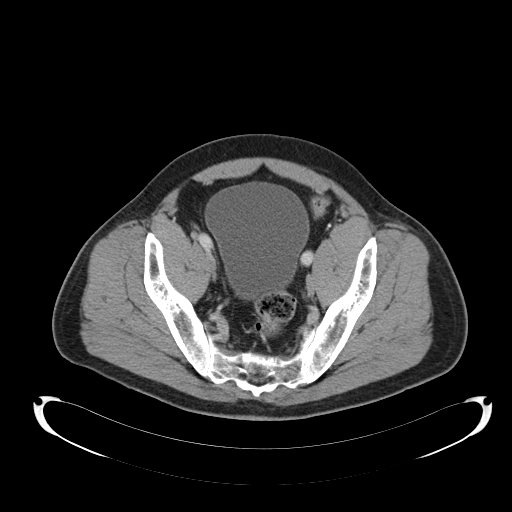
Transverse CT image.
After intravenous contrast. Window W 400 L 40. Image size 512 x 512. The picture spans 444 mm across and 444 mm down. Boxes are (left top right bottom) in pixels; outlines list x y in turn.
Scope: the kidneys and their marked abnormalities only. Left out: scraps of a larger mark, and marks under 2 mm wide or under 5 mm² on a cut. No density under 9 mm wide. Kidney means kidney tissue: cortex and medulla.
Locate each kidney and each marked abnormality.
No kidney is on this slice, which lies roughly 11 cm below the level of the kidneys.